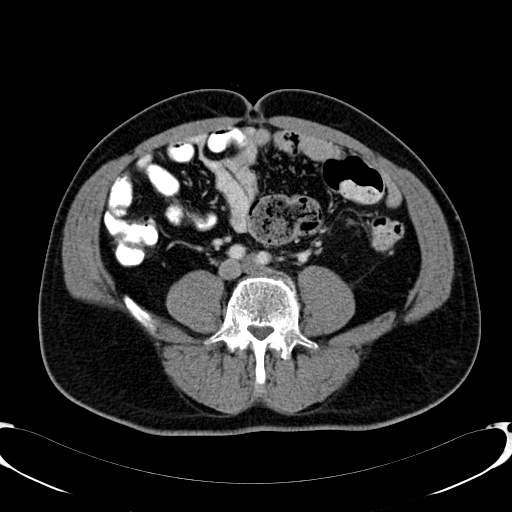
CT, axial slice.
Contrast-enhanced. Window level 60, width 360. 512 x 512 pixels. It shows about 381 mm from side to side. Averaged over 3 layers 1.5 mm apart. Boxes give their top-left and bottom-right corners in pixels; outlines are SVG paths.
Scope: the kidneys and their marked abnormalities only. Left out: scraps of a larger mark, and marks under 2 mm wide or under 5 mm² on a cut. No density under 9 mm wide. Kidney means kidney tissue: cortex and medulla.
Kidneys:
This slice is about 4 cm below the level of the kidneys and shows no kidney.